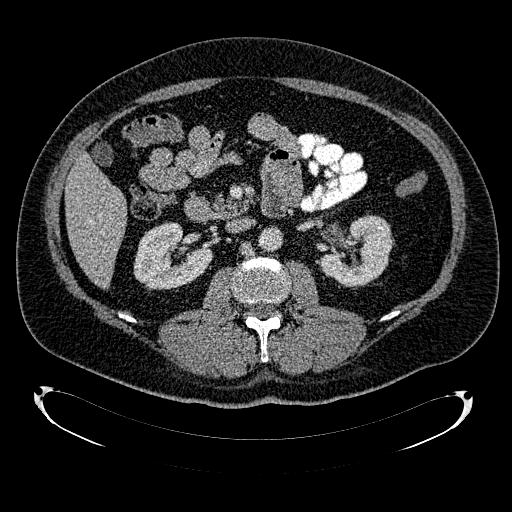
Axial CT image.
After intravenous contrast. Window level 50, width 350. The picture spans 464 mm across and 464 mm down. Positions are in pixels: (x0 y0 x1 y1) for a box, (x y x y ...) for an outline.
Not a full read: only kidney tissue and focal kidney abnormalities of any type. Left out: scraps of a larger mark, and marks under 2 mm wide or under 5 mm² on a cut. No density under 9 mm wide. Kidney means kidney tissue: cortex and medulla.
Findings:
Right kidney tissue: outline (168 222 174 222 178 224 182 229 182 241 170 256 171 267 177 268 184 261 188 252 197 249 209 249 212 253 212 260 206 267 204 273 197 280 188 283 180 288 159 290 149 287 140 282 135 276 134 268 139 244 143 237 156 226); the slice crosses its middle third. Left kidney tissue: outline (370 216 381 216 385 218 389 223 390 234 392 239 392 246 389 252 389 261 386 268 375 281 368 283 364 286 360 285 353 288 345 287 328 277 320 266 321 259 329 254 333 254 338 256 347 265 350 266 360 263 363 260 361 256 363 241 360 238 354 239 350 233 349 227 355 220).
No focal abnormality is marked in either kidney on this image.